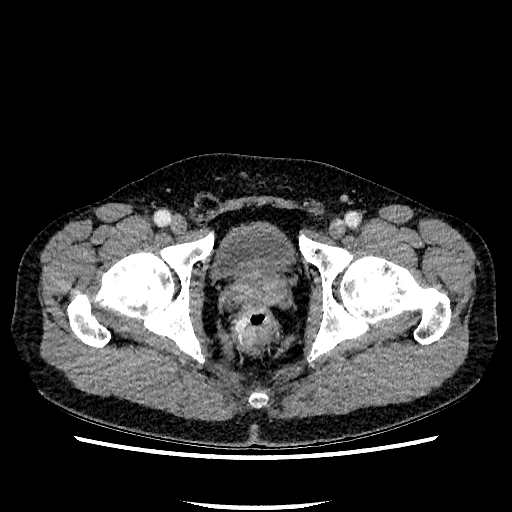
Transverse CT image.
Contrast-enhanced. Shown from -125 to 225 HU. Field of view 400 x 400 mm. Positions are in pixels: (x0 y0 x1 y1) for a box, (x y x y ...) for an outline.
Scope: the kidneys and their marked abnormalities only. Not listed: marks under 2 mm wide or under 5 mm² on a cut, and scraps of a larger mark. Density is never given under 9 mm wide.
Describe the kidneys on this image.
The slice lies below the level of the kidneys, by roughly 20 cm; no kidney tissue is cut.